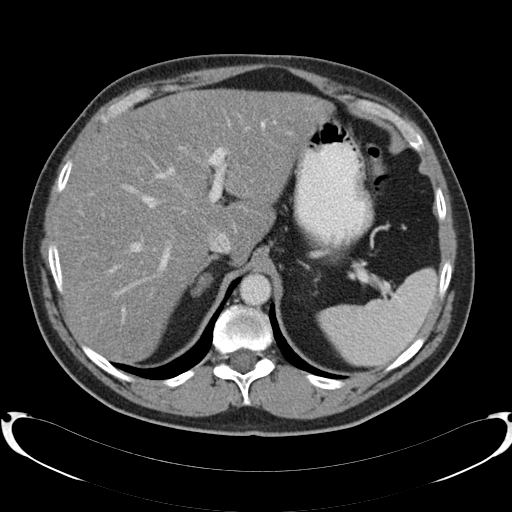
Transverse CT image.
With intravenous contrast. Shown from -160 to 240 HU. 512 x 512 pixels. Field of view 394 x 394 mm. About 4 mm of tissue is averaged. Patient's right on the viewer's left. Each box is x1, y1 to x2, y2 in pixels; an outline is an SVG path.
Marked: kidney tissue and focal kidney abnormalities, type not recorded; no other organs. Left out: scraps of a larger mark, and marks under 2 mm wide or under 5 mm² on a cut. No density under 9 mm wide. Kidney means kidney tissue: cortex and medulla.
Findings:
This slice is less than 3 cm above the level of the kidneys and shows no kidney.